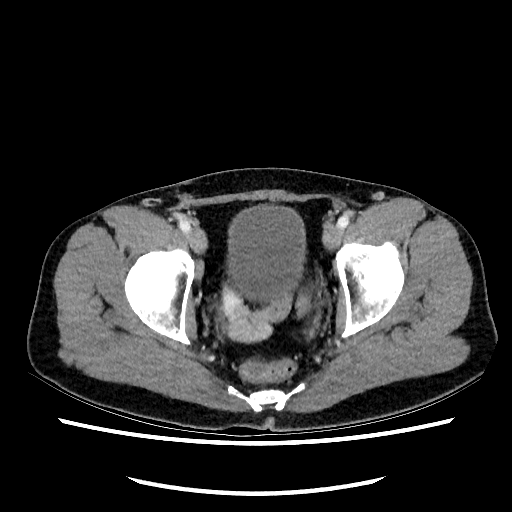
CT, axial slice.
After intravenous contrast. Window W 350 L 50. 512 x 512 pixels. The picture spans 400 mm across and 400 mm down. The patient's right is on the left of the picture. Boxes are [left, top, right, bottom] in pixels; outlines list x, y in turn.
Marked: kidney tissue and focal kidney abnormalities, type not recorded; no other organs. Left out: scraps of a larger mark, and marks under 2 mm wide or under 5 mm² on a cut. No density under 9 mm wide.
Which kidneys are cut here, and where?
No kidney is on this slice, which lies about 16 cm below the level of the kidneys.
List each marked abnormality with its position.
None.